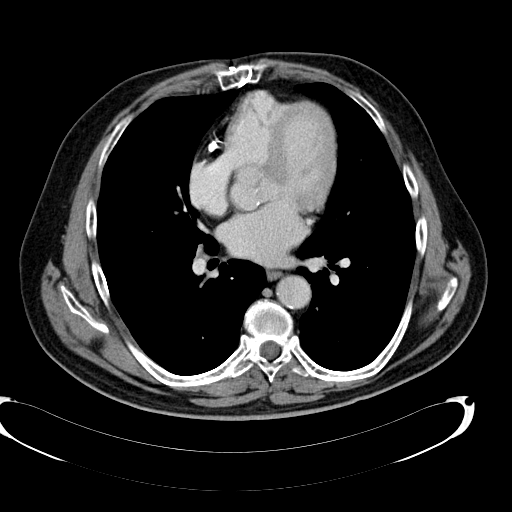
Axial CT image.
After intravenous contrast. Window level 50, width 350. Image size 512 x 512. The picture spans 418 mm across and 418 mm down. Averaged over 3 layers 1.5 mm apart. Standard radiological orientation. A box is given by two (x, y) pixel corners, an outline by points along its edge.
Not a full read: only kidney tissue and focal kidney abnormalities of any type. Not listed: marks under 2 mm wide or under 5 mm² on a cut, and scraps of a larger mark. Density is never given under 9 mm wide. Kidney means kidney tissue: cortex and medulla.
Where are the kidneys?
This slice is roughly 13 cm above the level of the kidneys and shows no kidney.
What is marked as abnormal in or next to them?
None.